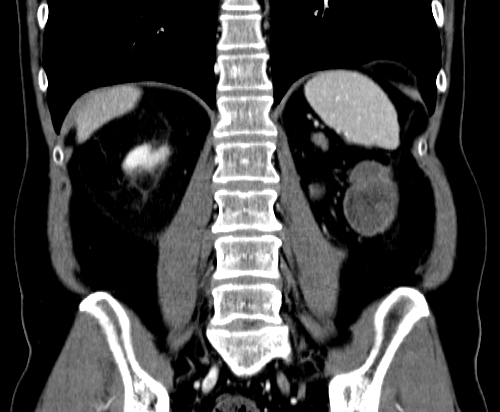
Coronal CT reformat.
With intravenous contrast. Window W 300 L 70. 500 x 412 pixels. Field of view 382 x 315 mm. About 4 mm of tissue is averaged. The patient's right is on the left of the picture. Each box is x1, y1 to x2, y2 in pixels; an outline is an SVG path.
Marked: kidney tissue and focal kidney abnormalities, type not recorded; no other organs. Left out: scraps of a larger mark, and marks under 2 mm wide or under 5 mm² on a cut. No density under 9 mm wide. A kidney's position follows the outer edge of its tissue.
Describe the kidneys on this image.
The right renal parenchyma is at x1=122 y1=143 x2=169 y2=171. The left kidney is not seen on this cut.